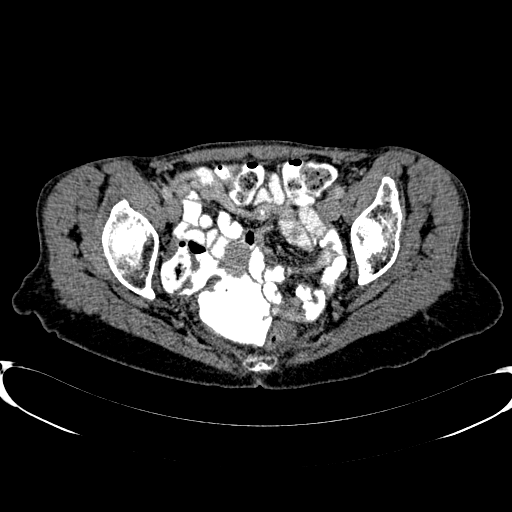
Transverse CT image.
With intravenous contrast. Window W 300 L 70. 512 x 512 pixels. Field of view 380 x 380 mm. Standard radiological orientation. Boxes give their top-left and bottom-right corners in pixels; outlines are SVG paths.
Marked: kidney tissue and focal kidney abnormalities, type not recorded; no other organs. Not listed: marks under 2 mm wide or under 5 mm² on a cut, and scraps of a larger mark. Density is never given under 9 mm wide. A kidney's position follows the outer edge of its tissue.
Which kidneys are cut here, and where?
The slice lies below the level of the kidneys, by roughly 12 cm; no kidney tissue is cut.
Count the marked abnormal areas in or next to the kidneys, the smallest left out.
None.